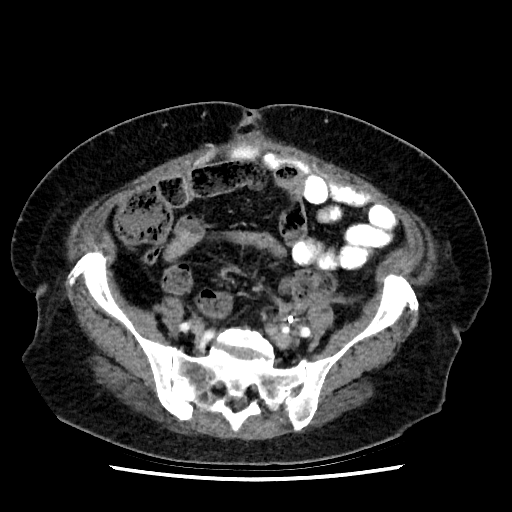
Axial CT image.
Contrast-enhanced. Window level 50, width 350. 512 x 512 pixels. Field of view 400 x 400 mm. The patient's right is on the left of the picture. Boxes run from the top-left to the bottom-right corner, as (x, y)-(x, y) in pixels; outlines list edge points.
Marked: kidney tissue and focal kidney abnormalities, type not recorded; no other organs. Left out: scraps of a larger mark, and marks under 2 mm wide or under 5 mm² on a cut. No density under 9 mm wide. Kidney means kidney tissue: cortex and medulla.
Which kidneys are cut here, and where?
No kidney is on this slice, which lies about 6 cm below the level of the kidneys.
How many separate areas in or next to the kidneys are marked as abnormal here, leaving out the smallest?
None.